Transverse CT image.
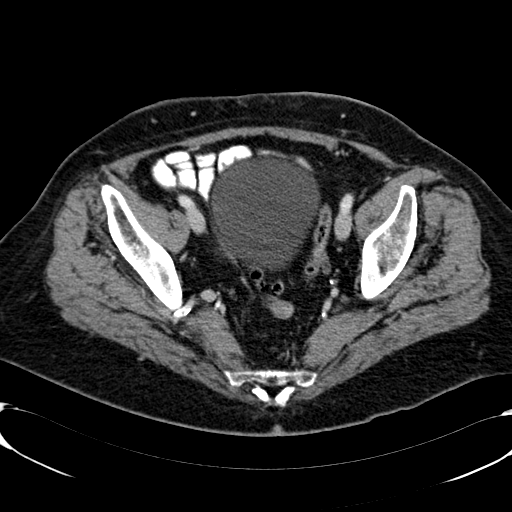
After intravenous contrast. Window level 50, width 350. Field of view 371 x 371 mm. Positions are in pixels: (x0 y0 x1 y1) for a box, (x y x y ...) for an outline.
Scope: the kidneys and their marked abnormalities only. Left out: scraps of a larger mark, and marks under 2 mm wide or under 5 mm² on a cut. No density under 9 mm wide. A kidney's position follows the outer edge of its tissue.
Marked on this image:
This slice is about 12 cm below the level of the kidneys and shows no kidney.